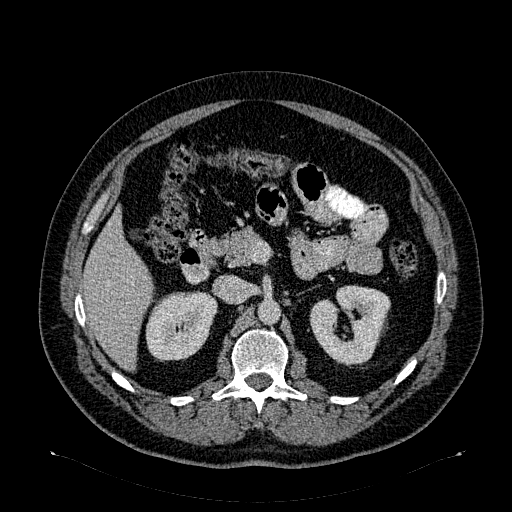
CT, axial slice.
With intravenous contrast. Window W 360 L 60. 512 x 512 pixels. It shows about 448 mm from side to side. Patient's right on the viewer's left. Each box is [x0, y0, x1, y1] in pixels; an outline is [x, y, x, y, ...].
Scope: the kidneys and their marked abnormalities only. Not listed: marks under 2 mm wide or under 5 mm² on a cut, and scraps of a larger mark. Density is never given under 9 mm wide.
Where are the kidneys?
Right kidney [145, 291, 219, 362], at the level of its upper third. Left kidney [309, 284, 391, 367], cut through its middle third.
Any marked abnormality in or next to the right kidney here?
No. No focal abnormality is recorded in the right kidney on this cut.
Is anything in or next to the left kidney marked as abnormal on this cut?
No. No focal abnormality is marked in the left kidney on this image.